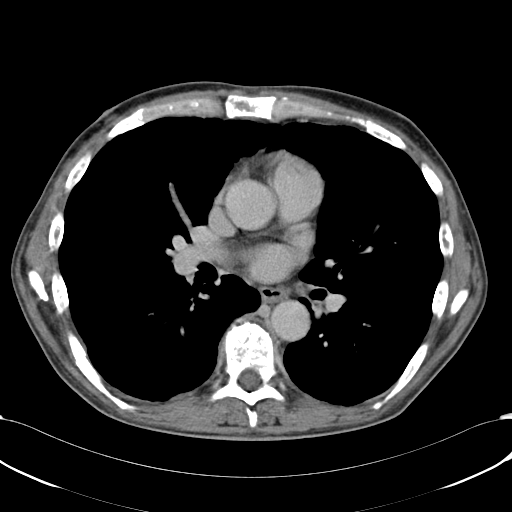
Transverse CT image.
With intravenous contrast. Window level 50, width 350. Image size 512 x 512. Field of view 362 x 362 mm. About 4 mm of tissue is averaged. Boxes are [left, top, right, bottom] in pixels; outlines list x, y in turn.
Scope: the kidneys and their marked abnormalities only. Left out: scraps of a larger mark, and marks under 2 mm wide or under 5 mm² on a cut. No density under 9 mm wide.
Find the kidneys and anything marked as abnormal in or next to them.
No kidney is on this slice, which lies about 13 cm above the level of the kidneys.